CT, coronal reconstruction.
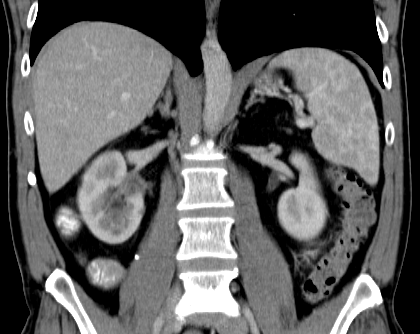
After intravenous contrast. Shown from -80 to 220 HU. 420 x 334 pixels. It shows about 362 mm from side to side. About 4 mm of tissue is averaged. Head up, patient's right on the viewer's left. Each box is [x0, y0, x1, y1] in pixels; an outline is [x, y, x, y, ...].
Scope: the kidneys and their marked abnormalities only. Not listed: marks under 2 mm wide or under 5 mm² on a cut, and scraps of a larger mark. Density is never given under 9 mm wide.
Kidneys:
Right kidney tissue: outline [107, 151, 118, 151, 122, 154, 128, 175, 124, 177, 126, 180, 126, 183, 123, 186, 124, 188, 133, 188, 143, 184, 146, 187, 144, 196, 144, 209, 141, 212, 141, 221, 136, 232, 123, 244, 106, 244, 96, 238, 89, 230, 79, 211, 79, 197, 82, 176, 93, 160, 102, 153]. Left kidney tissue: [276, 150, 329, 242].
19 x 13 mm lesion of the right kidney, medial part, at [122, 171, 146, 189]; average density 40 HU, lower than the kidney tissue beside it (about 75 HU). Lesion of the right kidney, at [139, 208, 146, 215]; only its edge is cut here.
No lesion is recorded in the left kidney on this cut.
Impression: two marked lesions on this image.